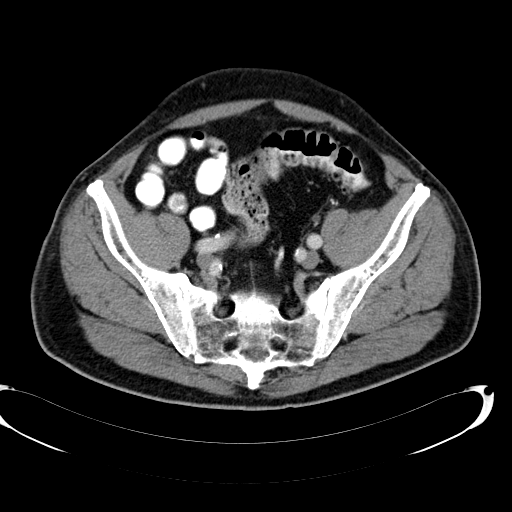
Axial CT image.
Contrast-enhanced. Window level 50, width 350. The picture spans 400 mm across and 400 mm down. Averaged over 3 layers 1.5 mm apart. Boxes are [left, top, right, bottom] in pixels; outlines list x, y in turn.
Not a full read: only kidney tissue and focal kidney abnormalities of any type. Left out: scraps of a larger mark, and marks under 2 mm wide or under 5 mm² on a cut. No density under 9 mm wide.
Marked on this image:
No kidney is on this slice, which lies roughly 9 cm below the level of the kidney.